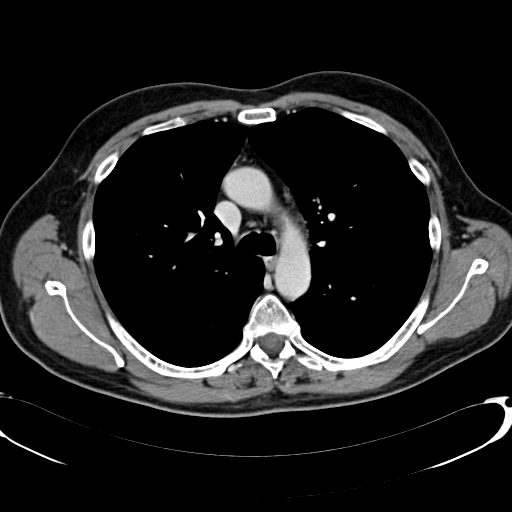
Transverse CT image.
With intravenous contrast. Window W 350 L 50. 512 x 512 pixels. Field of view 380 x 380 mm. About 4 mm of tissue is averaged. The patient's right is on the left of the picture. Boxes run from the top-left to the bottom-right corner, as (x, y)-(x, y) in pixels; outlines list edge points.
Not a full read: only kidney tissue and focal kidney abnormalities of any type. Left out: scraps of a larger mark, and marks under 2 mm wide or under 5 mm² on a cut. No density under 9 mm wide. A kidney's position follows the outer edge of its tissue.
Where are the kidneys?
This slice is about 15 cm above the level of the kidneys and shows no kidney.
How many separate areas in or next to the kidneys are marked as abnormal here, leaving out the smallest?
None.